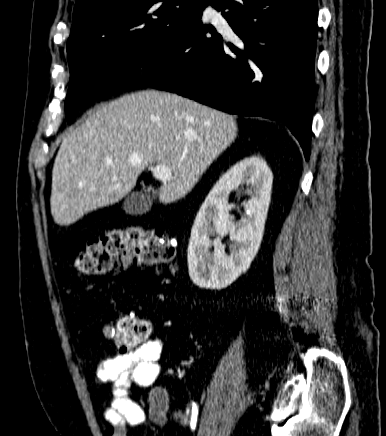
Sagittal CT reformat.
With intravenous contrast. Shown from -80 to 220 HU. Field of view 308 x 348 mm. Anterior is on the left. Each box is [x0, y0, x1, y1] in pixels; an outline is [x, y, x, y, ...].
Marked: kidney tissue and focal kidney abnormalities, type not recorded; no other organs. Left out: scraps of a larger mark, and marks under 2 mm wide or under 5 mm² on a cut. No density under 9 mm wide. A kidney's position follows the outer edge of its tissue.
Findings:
Right kidney tissue: outline [252, 156, 259, 156, 267, 162, 273, 177, 267, 219, 264, 224, 263, 237, 259, 250, 253, 260, 253, 263, 248, 270, 230, 285, 224, 289, 202, 289, 194, 284, 190, 277, 188, 267, 189, 240, 190, 235, 192, 233, 195, 218, 200, 207, 207, 198, 209, 192, 217, 183, 219, 178, 228, 169, 231, 169, 238, 162, 245, 158, 250, 158].
No focal abnormality is marked in the right kidney on this image.